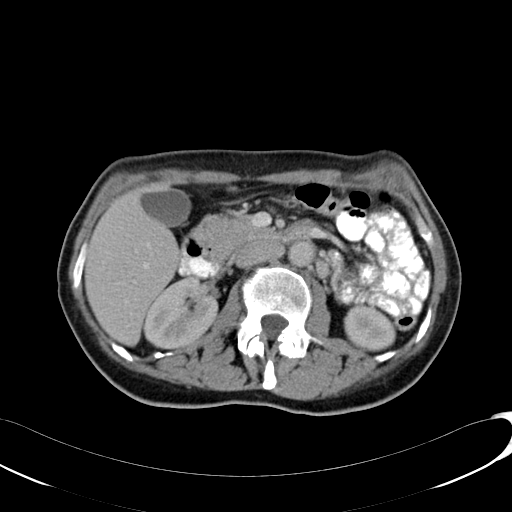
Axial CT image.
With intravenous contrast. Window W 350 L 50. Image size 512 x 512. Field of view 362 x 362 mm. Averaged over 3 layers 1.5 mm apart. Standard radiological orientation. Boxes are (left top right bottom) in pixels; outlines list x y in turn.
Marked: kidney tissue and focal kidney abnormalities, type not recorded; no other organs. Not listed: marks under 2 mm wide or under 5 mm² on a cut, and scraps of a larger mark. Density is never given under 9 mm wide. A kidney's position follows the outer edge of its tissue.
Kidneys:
Right kidney tissue: (143 275 221 351). Left kidney tissue: (342 305 398 353), at the level of its lower third.
No focal abnormality is recorded in either kidney on this cut.